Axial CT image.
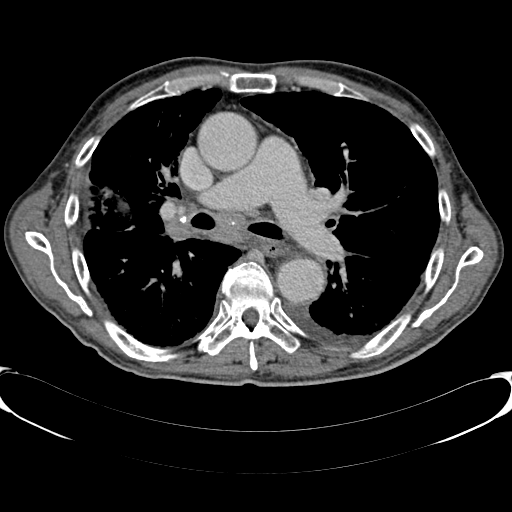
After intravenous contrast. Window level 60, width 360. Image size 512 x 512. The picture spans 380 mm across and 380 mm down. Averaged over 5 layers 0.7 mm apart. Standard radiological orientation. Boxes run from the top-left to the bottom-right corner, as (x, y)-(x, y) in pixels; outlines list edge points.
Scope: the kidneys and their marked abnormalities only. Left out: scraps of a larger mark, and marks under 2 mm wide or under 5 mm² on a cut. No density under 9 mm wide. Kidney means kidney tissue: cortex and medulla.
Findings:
No kidney is on this slice, which lies roughly 15 cm above the level of the kidneys.